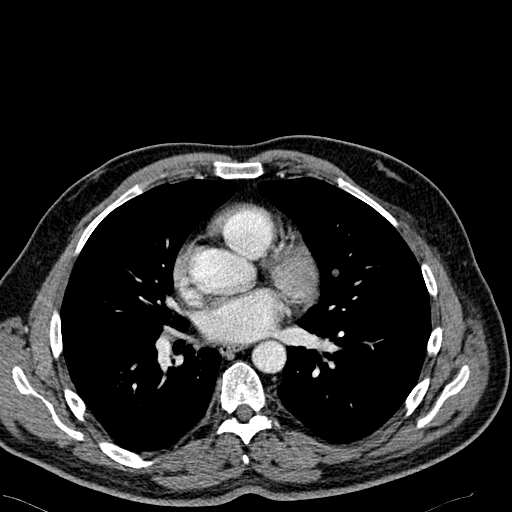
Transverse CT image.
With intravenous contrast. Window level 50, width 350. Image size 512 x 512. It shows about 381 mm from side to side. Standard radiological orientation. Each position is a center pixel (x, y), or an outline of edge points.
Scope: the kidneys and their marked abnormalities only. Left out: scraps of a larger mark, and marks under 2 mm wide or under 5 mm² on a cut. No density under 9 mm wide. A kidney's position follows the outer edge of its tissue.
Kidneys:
The slice lies above the level of the kidneys, by roughly 12 cm; no kidney tissue is cut.